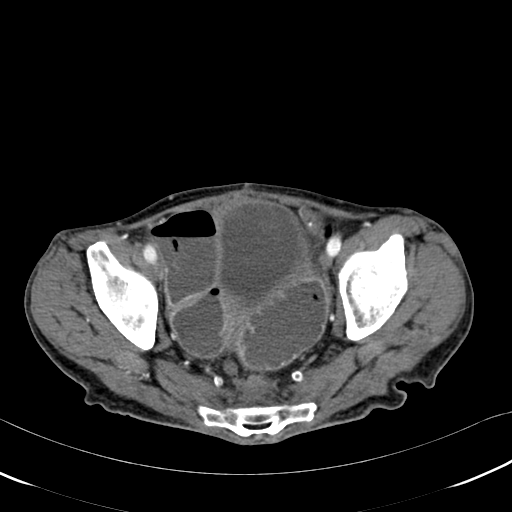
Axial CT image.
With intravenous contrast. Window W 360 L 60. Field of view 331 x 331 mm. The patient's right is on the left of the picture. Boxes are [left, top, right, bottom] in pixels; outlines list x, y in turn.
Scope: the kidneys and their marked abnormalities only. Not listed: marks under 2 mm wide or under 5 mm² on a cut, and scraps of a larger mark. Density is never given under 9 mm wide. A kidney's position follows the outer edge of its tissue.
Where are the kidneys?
This slice is roughly 15 cm below the level of the kidneys and shows no kidney.
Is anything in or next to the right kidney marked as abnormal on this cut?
No.
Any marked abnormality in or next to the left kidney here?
No.